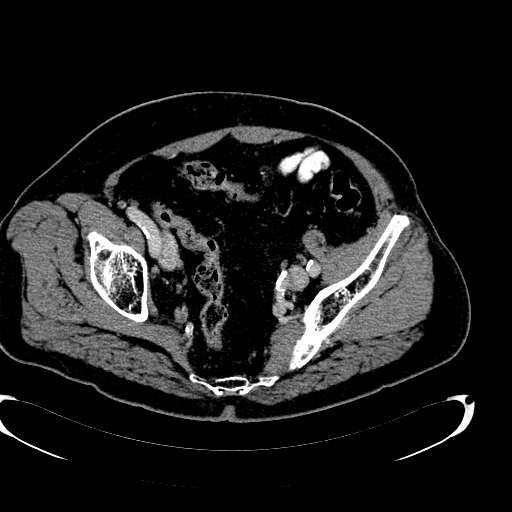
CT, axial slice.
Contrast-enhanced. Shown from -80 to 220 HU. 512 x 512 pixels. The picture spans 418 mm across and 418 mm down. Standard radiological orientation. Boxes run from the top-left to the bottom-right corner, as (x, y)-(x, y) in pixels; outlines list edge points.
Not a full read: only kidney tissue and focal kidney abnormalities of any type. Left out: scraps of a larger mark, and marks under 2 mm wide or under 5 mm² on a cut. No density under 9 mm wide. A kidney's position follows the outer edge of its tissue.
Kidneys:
The slice lies below the level of the kidneys, by about 10 cm; no kidney tissue is cut.